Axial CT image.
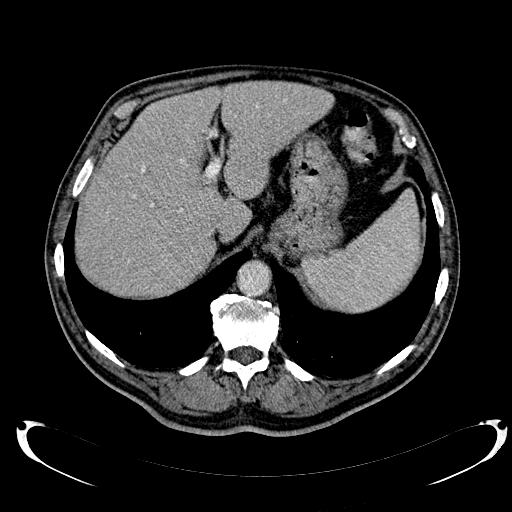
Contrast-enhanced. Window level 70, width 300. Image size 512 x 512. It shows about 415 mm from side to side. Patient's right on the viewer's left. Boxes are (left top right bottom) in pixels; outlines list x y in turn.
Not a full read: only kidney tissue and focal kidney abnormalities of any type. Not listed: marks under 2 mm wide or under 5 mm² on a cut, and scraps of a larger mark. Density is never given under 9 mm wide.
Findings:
No kidney is on this slice, which lies roughly 5 cm above the level of the kidneys.